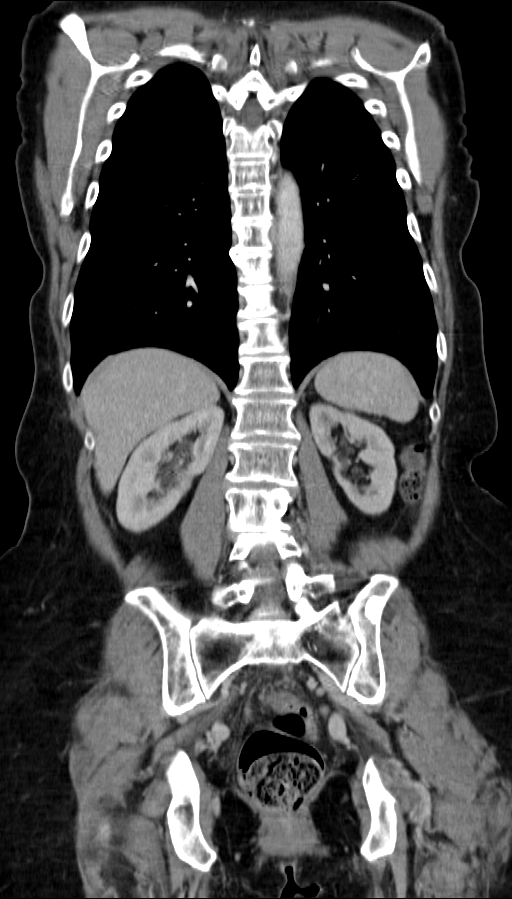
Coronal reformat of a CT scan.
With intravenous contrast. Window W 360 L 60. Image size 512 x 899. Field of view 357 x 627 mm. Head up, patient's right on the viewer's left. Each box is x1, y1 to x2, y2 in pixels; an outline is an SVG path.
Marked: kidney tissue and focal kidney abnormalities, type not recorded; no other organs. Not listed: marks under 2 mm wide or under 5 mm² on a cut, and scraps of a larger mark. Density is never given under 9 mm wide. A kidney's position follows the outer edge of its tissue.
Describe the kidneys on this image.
The right renal parenchyma is at x1=115 y1=404 x2=226 y2=533. Left kidney tissue: x1=308 y1=402 x2=399 y2=517.
No focal abnormality is recorded in either kidney on this cut.